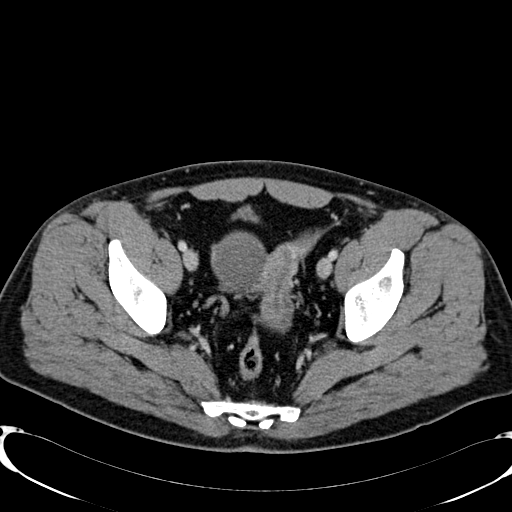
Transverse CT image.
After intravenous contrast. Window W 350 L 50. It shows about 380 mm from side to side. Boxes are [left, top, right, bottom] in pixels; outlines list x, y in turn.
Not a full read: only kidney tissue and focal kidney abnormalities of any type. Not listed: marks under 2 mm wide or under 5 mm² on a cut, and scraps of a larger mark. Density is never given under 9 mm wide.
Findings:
This slice is about 18 cm below the level of the kidneys and shows no kidney.